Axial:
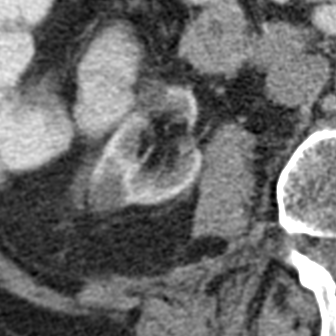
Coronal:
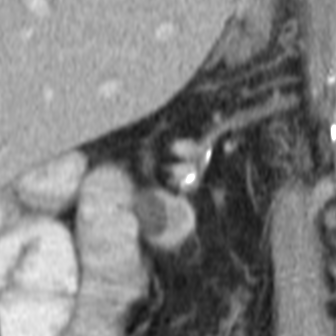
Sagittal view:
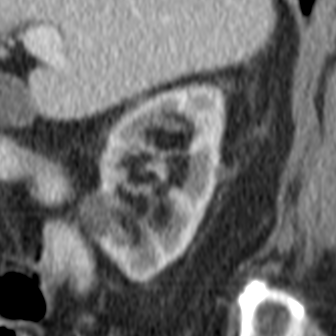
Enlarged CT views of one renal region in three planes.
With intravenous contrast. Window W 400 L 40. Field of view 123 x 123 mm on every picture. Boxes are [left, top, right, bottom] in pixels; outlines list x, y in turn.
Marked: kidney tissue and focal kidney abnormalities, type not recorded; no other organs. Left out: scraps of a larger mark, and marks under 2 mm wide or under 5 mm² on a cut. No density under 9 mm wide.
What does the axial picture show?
Right kidney tissue: outline [169, 86, 179, 86, 189, 91, 195, 101, 195, 107, 197, 109, 197, 124, 190, 127, 182, 115, 172, 115, 158, 119, 151, 126, 145, 136, 143, 154, 156, 165, 171, 165, 187, 151, 191, 149, 198, 151, 201, 158, 201, 168, 195, 178, 176, 195, 156, 203, 126, 204, 126, 184, 122, 178, 117, 175, 104, 175, 100, 177, 93, 186, 90, 186, 90, 180, 94, 174, 94, 170, 98, 166, 110, 142, 118, 132, 132, 107, 133, 106, 144, 115, 154, 112, 166, 102, 167, 87].
- 16 x 13 mm focal lesion of the right kidney, posterolateral part, at [88, 173, 128, 215]; average density 20 HU, lower than the kidney tissue beside it (about 110 HU).
- The right kidney has a focal lesion of 15 x 12 mm, anterior part, at [132, 76, 169, 117]; about 10 HU inside, close to water in density.
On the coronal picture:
Right kidney tissue: outline [158, 190, 169, 195, 183, 196, 192, 209, 194, 227, 180, 243, 169, 246, 164, 246, 158, 243, 167, 224, 167, 207, 158, 195].
20 x 14 mm focal lesion of the right kidney, at [126, 187, 170, 243].
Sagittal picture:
Right kidney tissue: outline [192, 85, 212, 86, 219, 89, 224, 98, 223, 107, 225, 111, 225, 129, 221, 138, 221, 171, 215, 182, 214, 191, 203, 214, 195, 239, 188, 251, 177, 260, 172, 261, 165, 269, 154, 277, 144, 281, 135, 280, 124, 273, 121, 267, 100, 243, 101, 238, 108, 236, 114, 230, 114, 225, 117, 222, 117, 218, 114, 215, 114, 202, 106, 191, 99, 188, 104, 154, 109, 146, 114, 127, 135, 106, 164, 92, 186, 88].
Focal lesion of the right kidney, anterior part, 19 x 15 mm, at [76, 187, 120, 242].
Axial [132, 76, 169, 117], coronal [126, 187, 170, 243] and sagittal [76, 187, 120, 242] show the same focal lesion: right kidney, anterior lower pole, transverse 15 mm, AP 15 mm, craniocaudal 19 mm.